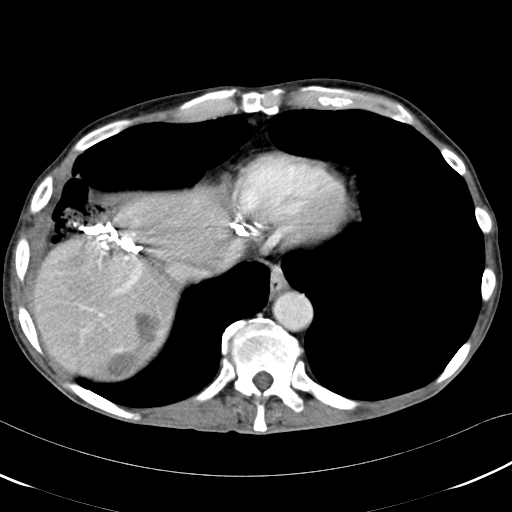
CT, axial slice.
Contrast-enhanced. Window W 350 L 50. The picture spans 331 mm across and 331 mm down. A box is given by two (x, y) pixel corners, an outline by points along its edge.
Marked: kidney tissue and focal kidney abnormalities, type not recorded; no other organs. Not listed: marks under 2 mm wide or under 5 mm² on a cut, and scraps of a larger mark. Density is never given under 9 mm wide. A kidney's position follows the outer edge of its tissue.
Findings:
No kidney is on this slice, which lies about 3 cm above the level of the kidneys.